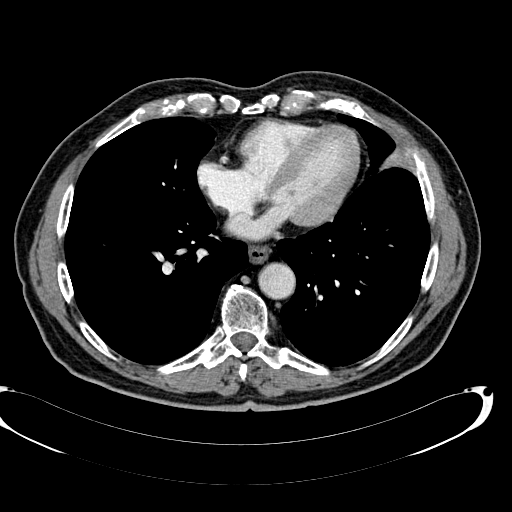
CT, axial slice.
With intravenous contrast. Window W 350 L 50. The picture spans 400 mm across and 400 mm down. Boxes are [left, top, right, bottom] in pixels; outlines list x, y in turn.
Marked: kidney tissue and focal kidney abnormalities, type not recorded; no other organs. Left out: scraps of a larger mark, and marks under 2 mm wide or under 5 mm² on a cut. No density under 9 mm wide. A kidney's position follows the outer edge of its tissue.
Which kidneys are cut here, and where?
The slice lies above the level of the kidney, by about 11 cm; no kidney tissue is cut.
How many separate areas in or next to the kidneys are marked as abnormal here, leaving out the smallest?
None.